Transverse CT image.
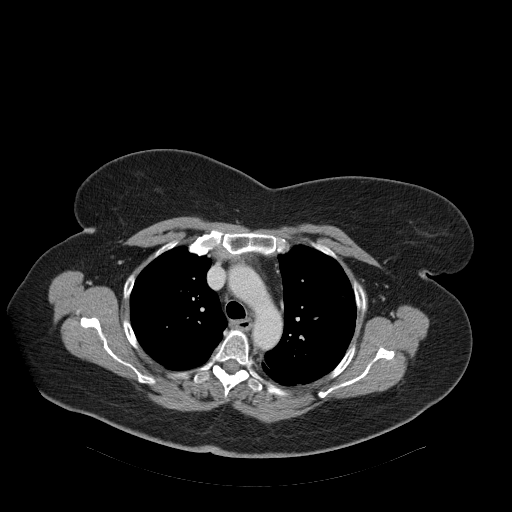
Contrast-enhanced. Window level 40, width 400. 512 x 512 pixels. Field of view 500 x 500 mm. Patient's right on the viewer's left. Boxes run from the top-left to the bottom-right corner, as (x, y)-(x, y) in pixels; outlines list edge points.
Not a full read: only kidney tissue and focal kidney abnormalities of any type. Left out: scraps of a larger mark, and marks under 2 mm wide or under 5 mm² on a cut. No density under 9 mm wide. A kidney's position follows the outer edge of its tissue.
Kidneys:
This slice is about 19 cm above the level of the kidneys and shows no kidney.